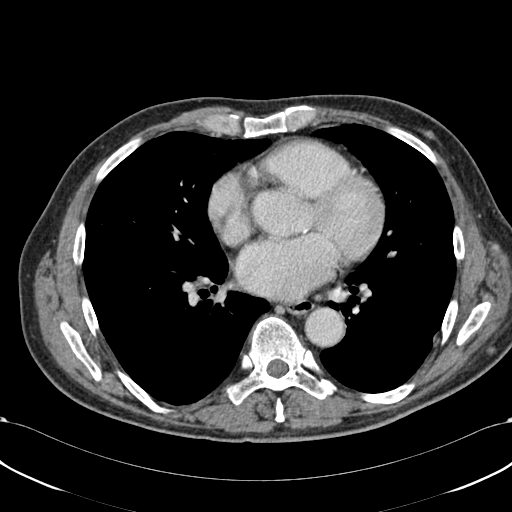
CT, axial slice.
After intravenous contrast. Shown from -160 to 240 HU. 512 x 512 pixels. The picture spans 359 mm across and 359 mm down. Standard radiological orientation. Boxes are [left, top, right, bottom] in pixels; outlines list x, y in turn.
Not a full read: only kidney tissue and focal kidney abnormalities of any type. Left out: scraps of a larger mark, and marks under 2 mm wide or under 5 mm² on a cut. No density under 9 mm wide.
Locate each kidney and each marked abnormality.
This slice is about 13 cm above the level of the kidneys and shows no kidney.